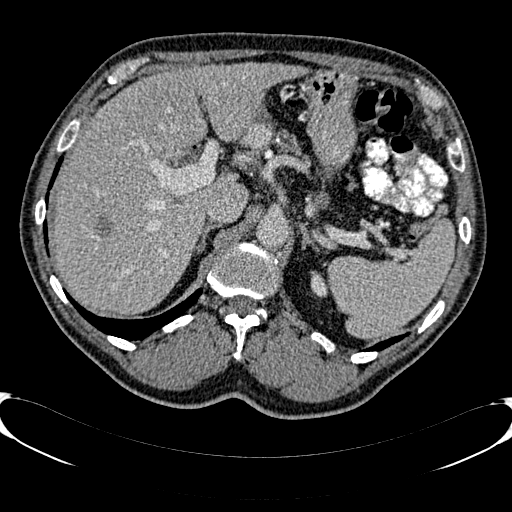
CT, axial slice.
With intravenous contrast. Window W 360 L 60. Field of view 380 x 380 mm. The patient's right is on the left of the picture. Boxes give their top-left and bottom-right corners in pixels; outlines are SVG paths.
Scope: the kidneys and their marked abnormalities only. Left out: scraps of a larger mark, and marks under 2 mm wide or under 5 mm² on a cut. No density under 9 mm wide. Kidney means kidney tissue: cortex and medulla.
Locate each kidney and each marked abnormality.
No right kidney on this image. The left renal parenchyma is at x1=308 y1=269 x2=329 y2=297, at the level of its upper pole.
No focal abnormality is marked in the left kidney on this image.